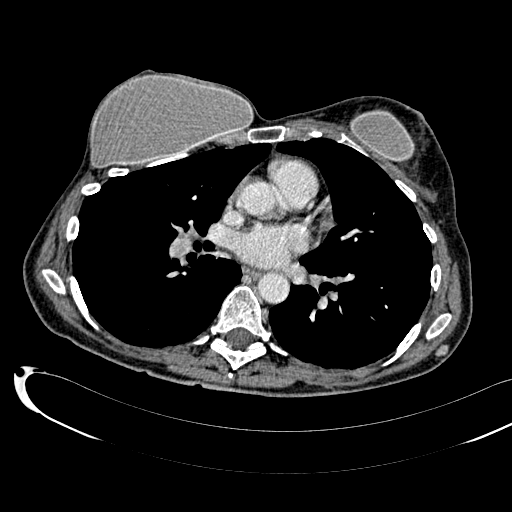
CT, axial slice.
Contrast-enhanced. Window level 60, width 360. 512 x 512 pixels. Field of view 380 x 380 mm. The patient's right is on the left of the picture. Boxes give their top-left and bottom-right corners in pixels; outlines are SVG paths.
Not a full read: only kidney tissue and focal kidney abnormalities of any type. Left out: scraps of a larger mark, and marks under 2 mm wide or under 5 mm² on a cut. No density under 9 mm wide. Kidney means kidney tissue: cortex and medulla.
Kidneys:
The slice lies above the level of the kidneys, by about 10 cm; no kidney tissue is cut.